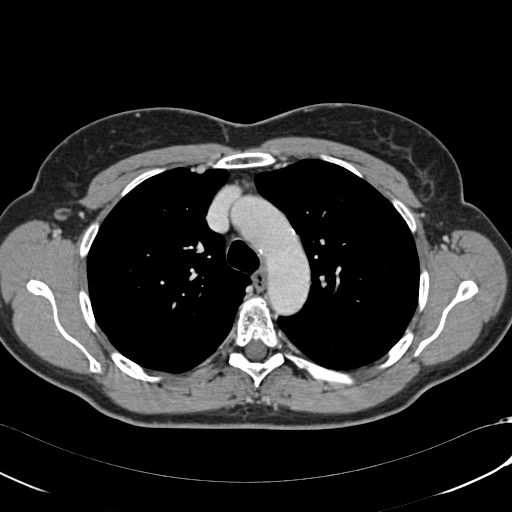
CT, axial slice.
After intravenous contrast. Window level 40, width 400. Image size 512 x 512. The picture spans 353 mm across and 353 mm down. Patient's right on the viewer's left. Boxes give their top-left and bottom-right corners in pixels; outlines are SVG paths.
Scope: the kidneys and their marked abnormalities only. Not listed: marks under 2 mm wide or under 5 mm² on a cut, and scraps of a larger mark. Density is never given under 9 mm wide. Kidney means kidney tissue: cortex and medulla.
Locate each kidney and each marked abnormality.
This slice is roughly 19 cm above the level of the kidneys and shows no kidney.